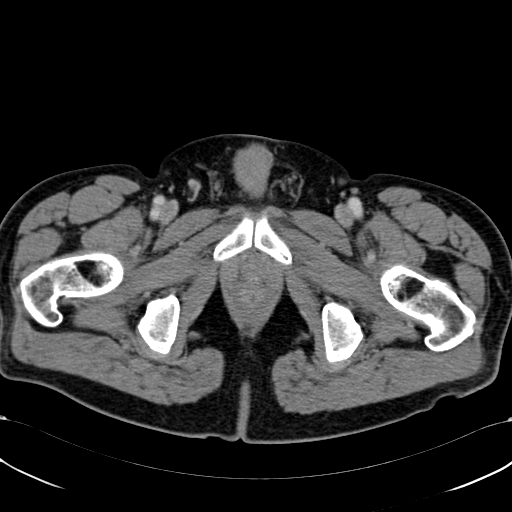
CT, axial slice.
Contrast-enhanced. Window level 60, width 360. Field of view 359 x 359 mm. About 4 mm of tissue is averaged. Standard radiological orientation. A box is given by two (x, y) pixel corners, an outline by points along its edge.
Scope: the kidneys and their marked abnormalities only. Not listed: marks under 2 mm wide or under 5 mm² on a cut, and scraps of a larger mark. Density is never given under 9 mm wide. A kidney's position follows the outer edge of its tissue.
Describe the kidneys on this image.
No kidney is on this slice, which lies about 19 cm below the level of the kidneys.